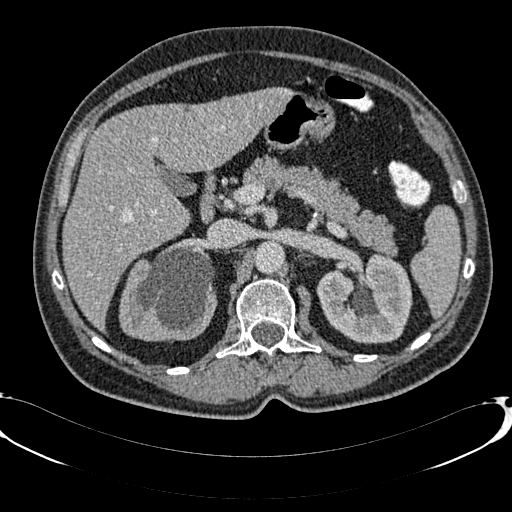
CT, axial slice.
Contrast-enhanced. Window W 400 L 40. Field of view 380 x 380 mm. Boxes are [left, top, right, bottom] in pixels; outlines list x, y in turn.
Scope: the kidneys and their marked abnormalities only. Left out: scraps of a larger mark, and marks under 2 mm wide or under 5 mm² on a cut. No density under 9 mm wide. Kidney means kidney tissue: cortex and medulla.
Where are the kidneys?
Right kidney tissue: [117, 258, 219, 343]. Left kidney tissue: [315, 254, 414, 346].
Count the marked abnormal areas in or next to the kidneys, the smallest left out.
None.
No focal abnormality is marked in either kidney on this image.